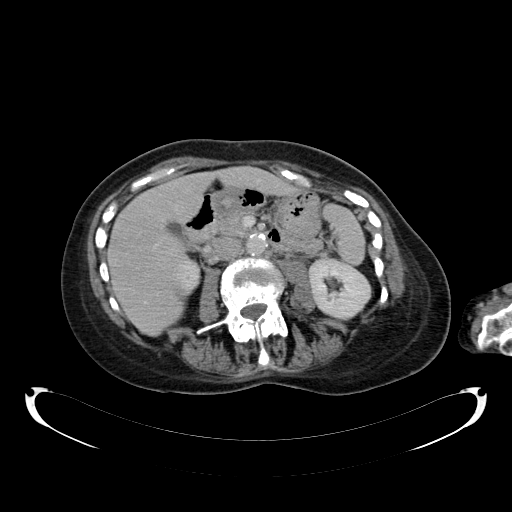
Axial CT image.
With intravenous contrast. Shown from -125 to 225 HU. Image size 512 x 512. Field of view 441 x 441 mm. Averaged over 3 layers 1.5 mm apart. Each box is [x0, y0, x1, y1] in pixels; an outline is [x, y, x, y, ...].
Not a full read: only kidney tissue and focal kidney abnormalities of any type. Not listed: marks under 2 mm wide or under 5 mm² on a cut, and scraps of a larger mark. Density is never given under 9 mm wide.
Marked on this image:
The right renal parenchyma is at [174, 258, 202, 297]. Left kidney [307, 257, 373, 322].
Left renal abnormality, at [326, 296, 332, 303]; under 5 mm on this cut.